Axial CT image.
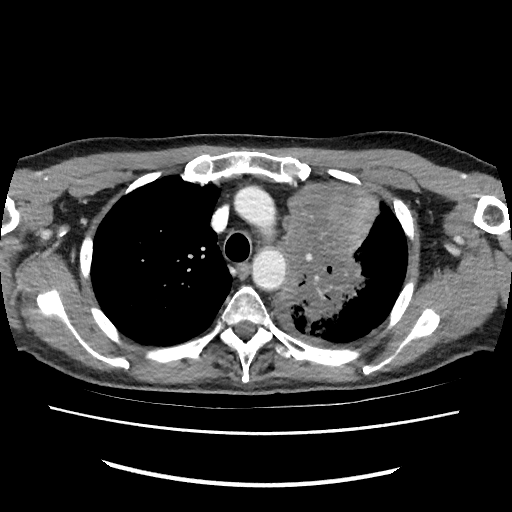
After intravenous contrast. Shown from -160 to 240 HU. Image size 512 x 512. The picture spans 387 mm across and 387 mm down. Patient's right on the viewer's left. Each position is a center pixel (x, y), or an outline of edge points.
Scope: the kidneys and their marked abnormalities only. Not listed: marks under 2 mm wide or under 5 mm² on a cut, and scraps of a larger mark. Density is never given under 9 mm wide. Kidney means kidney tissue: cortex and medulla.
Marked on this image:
The slice lies above the level of the kidney, by about 21 cm; no kidney tissue is cut.